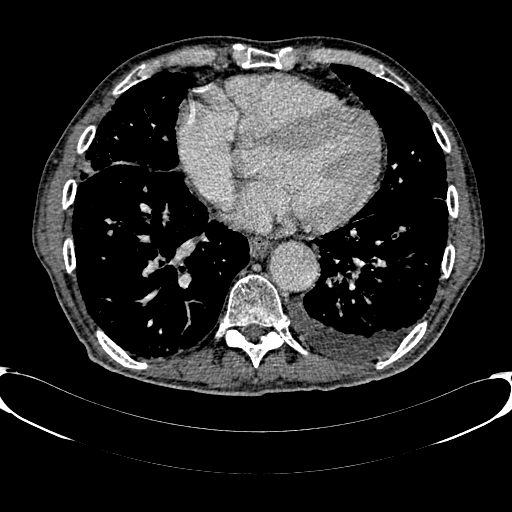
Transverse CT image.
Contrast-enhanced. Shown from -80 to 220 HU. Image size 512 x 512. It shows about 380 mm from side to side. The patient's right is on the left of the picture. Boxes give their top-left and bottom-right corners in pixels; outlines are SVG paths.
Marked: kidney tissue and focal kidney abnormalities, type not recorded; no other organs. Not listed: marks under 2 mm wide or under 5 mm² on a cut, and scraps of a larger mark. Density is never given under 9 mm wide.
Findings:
This slice is about 7 cm above the level of the kidneys and shows no kidney.